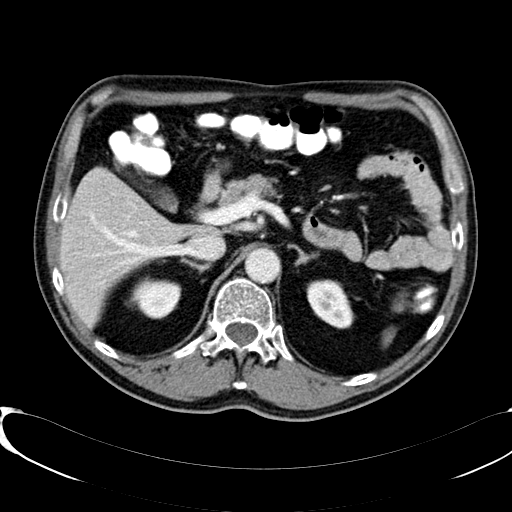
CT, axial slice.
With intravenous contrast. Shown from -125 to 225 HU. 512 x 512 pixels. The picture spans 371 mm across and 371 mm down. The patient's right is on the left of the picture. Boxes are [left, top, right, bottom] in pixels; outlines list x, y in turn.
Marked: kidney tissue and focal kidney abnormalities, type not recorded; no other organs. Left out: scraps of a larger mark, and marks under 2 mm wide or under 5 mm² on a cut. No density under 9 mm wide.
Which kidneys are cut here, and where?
Right kidney [132, 281, 181, 319], at the level of its upper pole. Left kidney tissue: [306, 280, 354, 330], at the level of its upper pole.
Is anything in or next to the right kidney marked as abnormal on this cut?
No. No abnormality is recorded in the right kidney on this cut.
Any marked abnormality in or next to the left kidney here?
No. No focal abnormality is marked in the left kidney on this image.